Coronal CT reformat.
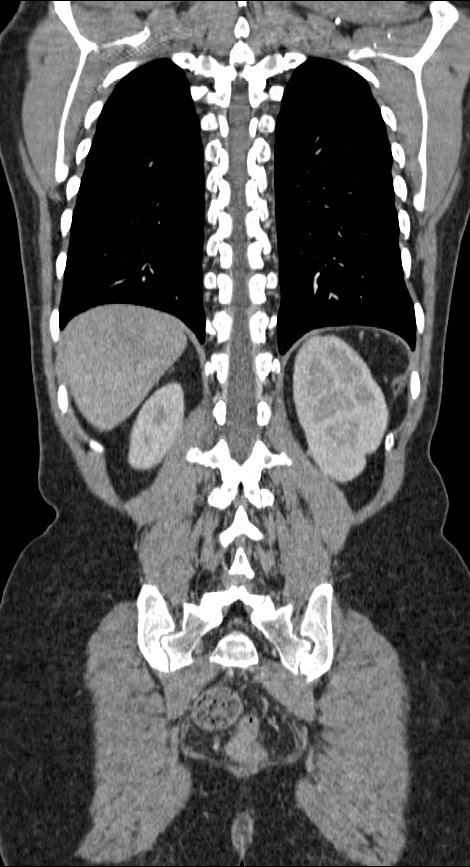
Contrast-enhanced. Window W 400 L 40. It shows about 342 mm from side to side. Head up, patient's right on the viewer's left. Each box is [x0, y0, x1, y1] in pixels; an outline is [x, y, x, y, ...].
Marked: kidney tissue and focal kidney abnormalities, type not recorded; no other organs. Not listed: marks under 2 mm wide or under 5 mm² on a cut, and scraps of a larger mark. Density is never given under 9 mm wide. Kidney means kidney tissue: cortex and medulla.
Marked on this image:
The right renal parenchyma is at [126, 380, 187, 471]. Left kidney tissue: [292, 332, 390, 483].
No focal abnormality is recorded in either kidney on this cut.